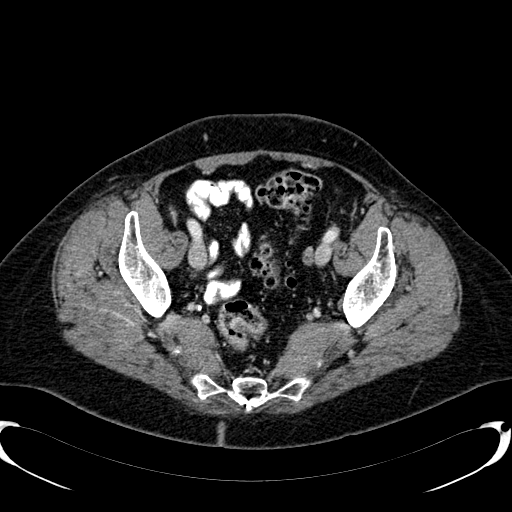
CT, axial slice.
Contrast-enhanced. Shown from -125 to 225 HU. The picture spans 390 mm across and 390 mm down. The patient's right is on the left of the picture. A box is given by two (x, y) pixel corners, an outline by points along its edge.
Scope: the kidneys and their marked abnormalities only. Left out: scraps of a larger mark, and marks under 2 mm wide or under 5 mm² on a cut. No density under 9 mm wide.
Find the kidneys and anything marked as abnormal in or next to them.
This slice is roughly 11 cm below the level of the kidney and shows no kidney.